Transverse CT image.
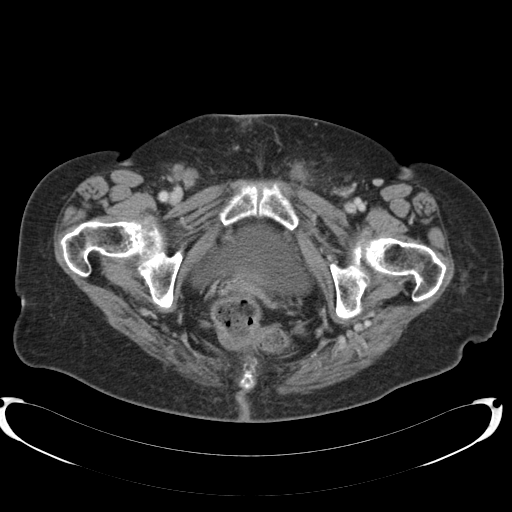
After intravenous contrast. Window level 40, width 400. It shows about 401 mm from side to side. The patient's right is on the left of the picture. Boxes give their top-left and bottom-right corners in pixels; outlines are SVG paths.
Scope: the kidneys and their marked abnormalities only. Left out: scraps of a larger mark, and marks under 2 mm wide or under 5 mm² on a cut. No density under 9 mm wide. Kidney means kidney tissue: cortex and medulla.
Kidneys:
This slice is about 16 cm below the level of the kidneys and shows no kidney.